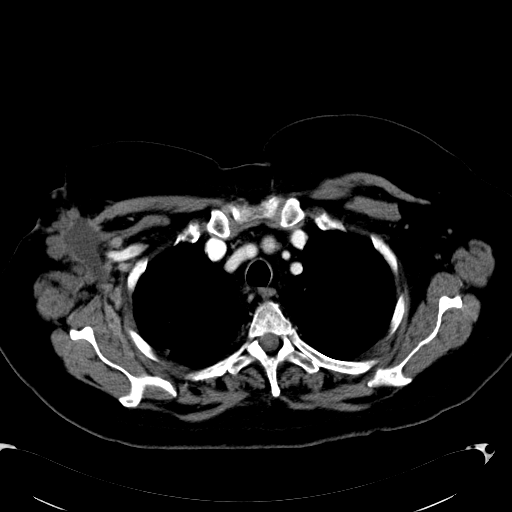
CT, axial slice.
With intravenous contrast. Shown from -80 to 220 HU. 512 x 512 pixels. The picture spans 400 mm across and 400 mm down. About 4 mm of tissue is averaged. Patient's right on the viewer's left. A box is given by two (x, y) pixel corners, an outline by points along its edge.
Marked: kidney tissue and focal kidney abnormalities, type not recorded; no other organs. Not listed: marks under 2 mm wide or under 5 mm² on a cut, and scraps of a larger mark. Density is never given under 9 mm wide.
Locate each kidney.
This slice is about 21 cm above the level of the kidneys and shows no kidney.
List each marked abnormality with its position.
None.